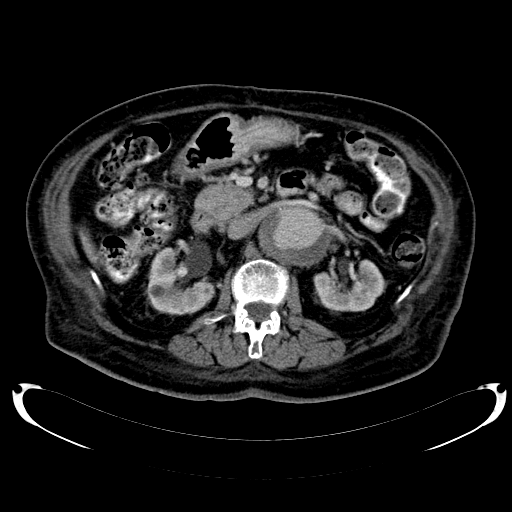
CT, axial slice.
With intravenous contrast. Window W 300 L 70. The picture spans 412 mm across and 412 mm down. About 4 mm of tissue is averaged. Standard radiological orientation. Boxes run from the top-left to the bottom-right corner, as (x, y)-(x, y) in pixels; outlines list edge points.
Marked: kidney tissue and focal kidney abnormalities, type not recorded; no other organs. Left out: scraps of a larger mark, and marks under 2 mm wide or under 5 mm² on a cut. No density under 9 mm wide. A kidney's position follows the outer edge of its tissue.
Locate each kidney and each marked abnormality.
Right kidney tissue: outline (168, 247) (174, 252) (175, 255) (175, 286) (177, 288) (185, 289) (192, 287) (196, 282) (201, 281) (209, 282) (214, 286) (213, 298) (199, 311) (191, 314) (170, 314) (167, 312) (160, 311) (159, 309) (154, 307) (148, 298) (148, 294) (151, 294) (154, 298) (160, 298) (165, 293) (164, 288) (158, 284) (153, 285) (151, 289) (149, 291) (147, 290) (149, 282) (150, 266) (152, 265) (154, 257) (157, 255) (158, 252) (167, 249); the slice crosses its interpolar region. Left kidney tissue: (312, 258)-(386, 314), cut through its interpolar region.
The right kidney has a lesion of 1.3 x 1.1 cm, lateral part, at (148, 283)-(166, 299); average density 15 HU, lower than the kidney tissue beside it (about 100 HU). Lesion of the right kidney, medial part, 0.5 x 0.5 cm, at (203, 286)-(211, 294).